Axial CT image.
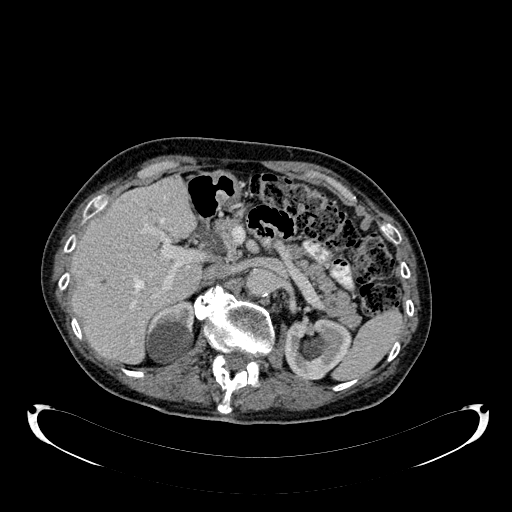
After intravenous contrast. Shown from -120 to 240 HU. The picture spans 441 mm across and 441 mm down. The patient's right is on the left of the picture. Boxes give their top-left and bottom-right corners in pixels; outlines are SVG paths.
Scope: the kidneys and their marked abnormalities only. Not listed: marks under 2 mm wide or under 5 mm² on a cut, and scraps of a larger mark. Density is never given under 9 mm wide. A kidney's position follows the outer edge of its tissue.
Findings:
Right kidney tissue: outline M180 304H190L194 308V321L192 326V332L188 330L185 323L180 321L176 320L171 321L170 319H167L164 320L162 323H159L152 332L149 333L151 322L158 313L171 306H175Z, cut through its upper pole. Left kidney tissue: x1=283 y1=317 x2=353 y2=382.
- The right kidney has a focal lesion of 43 x 37 mm, posterior part, outline M166 319L186 323L188 329L193 333V341L187 355L174 362L160 363L154 361L149 356L146 349V345L144 344L148 334L156 325Z; mean about 5 HU, close to water in density, darker than the nearby kidney tissue (about 105 HU).
The left kidney shows no marked focal lesion here.